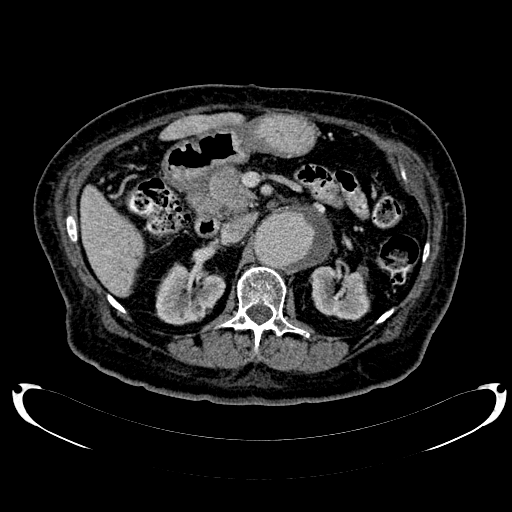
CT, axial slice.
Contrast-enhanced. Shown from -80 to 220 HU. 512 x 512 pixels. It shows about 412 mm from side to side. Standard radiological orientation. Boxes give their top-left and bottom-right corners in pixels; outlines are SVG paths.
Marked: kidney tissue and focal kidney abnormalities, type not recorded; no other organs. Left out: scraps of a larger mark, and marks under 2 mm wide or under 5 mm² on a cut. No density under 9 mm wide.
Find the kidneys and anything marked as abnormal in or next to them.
Right kidney tissue: outline M175 262H179L189 272L184 288V292L189 296H193L195 294L201 280L208 275L221 277L225 283V290L222 293L221 297L217 300L213 307H207L205 309L204 317L199 316L196 319V321L185 323L182 325H174L163 321L158 316L157 309V293L160 283L162 282L170 267Z. Left kidney tissue: outline M319 267H332L335 270L336 281L334 282V294L338 299H341L346 295L347 291L343 282L345 279V275L347 273H352L358 270L362 275L366 274L365 285L367 286V292L370 299L369 311L359 319H344L336 316H328L327 314H324L319 311L316 305L314 304L312 298V282L314 280L312 273Z; the slice crosses its upper third.
[{"finding": "lesion", "kidney": "right", "site": "posteromedial part", "size": "6 x 5 mm", "location": "x1=195 y1=304 x2=204 y2=313"},
{"finding": "lesion", "kidney": "right", "site": "posteromedial part", "size": "5 x 4 mm", "location": "x1=195 y1=315 x2=203 y2=322"},
{"finding": "lesion", "kidney": "right", "site": "posteromedial part", "size": "8 x 6 mm", "location": "x1=204 y1=306 x2=214 y2=316"},
{"finding": "lesion", "kidney": "left", "notes": "smaller than 5 mm in this plane", "location": "x1=308 y1=276 x2=315 y2=284"},
{"finding": "lesion", "kidney": "left", "site": "anterolateral part", "size": "9 x 7 mm", "location": "x1=357 y1=264 x2=370 y2=276"}]